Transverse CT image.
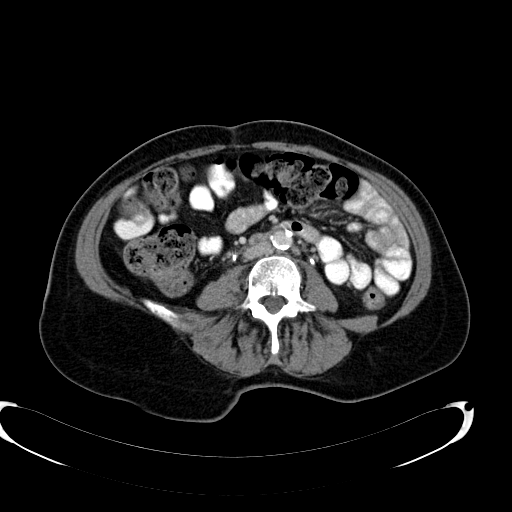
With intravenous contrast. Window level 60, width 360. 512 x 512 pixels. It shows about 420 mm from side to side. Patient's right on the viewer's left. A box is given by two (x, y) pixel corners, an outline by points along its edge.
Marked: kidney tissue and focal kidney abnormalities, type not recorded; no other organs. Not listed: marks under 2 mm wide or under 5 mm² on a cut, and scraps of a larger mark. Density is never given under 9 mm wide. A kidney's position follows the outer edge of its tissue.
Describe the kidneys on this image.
This slice is less than 3 cm below the level of the kidneys and shows no kidney.